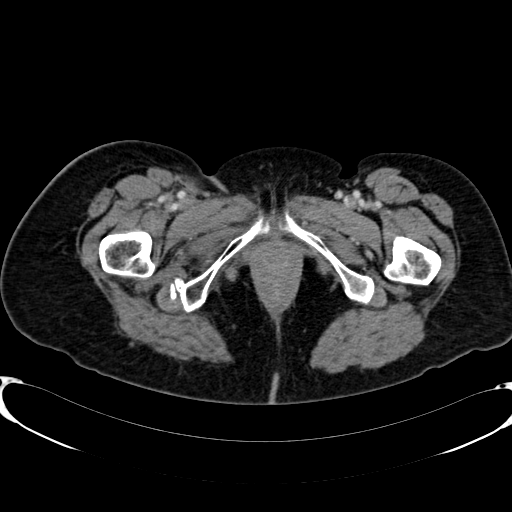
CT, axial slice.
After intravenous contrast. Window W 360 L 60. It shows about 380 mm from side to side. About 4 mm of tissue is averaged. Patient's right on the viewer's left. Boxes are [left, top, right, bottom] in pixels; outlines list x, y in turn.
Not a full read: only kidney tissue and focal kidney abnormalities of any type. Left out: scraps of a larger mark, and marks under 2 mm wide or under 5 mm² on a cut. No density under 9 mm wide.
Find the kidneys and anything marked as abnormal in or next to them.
This slice is roughly 20 cm below the level of the kidneys and shows no kidney.